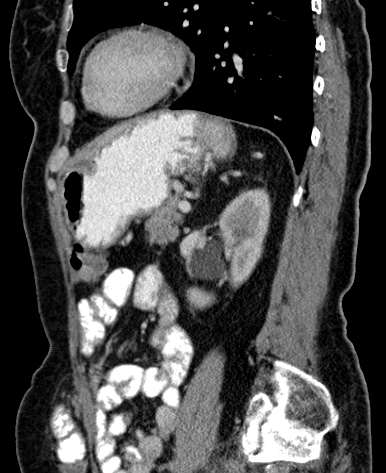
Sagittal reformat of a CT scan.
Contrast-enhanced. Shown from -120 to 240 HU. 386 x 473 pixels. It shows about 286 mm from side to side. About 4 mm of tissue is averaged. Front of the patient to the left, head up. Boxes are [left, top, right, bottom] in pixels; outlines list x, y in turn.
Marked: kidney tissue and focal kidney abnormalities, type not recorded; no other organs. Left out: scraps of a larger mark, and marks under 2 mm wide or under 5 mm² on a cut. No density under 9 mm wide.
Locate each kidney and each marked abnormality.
Left kidney tissue: in two parts, outline [191, 289, 194, 290, 204, 290, 208, 292, 212, 296, 212, 302, 202, 307, 194, 306, 190, 302, 190, 299, 188, 296, 188, 291] and outline [251, 190, 263, 190, 269, 196, 270, 211, 268, 220, 268, 234, 259, 254, 255, 269, 242, 284, 237, 285, 235, 284, 233, 275, 234, 253, 232, 249, 227, 245, 224, 239, 220, 227, 220, 218, 224, 213, 225, 209, 237, 196].
No focal lesion is recorded in the left kidney on this cut.